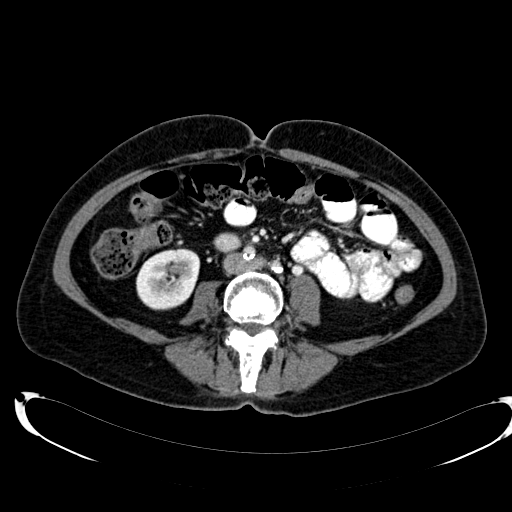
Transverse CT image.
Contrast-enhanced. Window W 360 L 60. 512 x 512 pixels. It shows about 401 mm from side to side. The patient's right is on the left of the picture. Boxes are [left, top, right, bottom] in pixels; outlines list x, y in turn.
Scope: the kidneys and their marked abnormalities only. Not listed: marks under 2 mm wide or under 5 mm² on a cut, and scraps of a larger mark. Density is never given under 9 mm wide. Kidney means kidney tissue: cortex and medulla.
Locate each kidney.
Right kidney tissue: outline [180, 249, 188, 249, 195, 253, 199, 258, 199, 273, 194, 289, 191, 292, 191, 295, 190, 294, 184, 302, 168, 308, 148, 307, 143, 303, 138, 293, 137, 284, 140, 271, 153, 256, 168, 250]; the slice crosses its lower pole. The left kidney is not seen on this cut.
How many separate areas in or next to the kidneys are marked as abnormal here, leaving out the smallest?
None.
The right kidney shows no marked abnormality here.